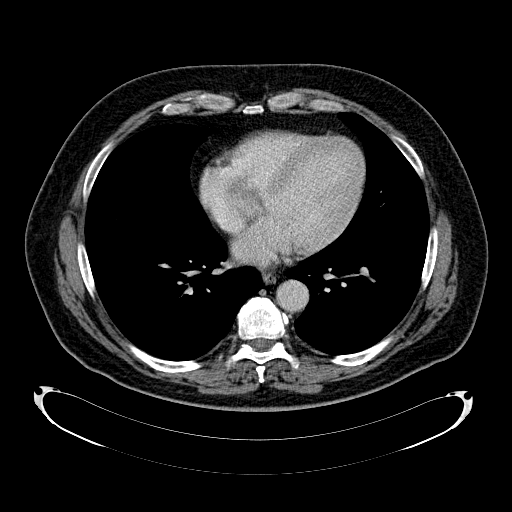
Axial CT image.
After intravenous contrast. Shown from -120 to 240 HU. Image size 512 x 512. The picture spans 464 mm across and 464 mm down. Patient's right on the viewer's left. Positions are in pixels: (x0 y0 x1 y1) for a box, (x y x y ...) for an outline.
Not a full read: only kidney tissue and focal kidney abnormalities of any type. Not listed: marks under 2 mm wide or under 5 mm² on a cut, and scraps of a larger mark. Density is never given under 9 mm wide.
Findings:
The slice lies above the level of the kidneys, by roughly 10 cm; no kidney tissue is cut.